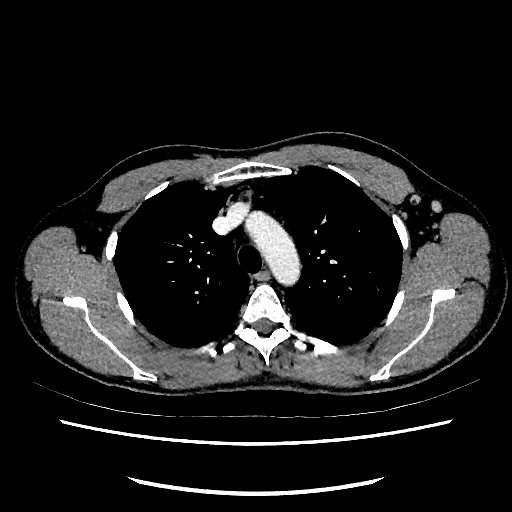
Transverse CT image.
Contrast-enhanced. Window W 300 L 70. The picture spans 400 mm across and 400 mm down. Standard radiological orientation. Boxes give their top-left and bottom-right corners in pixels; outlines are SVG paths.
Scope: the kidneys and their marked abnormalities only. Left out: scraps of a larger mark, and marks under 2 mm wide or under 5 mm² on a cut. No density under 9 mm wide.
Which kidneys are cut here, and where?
No kidney is on this slice, which lies about 22 cm above the level of the kidneys.
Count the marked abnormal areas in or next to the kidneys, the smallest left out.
None.